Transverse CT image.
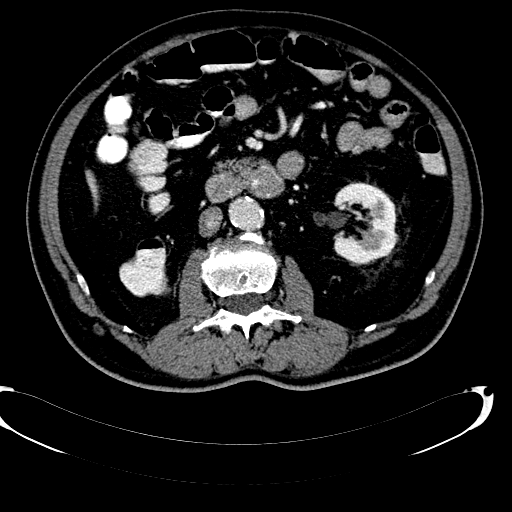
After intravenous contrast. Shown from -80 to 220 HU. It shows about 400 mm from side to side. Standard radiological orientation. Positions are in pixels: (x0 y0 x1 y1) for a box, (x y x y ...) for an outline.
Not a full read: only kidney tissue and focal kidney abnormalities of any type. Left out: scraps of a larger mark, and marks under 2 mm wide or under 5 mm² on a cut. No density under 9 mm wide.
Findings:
The right renal fossa holds no kidney. Left kidney tissue: outline (351 183 367 183 371 184 372 186 380 188 393 202 396 210 396 224 394 227 396 235 393 238 397 244 394 246 393 250 387 256 367 262 366 264 356 264 355 262 344 259 343 257 338 255 337 252 334 250 335 237 338 235 343 235 344 237 353 237 360 239 362 237 362 232 364 230 368 230 371 226 369 211 363 205 344 204 337 206 334 204 335 196 337 195 340 189), cut through its interpolar region.
Left renal focal lesion, at (392 234 402 245); only its edge is cut here.